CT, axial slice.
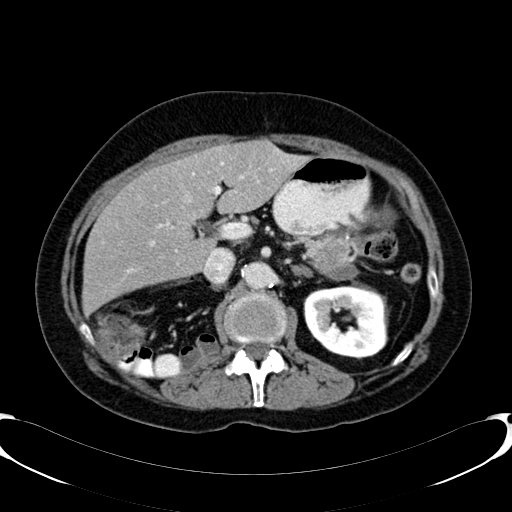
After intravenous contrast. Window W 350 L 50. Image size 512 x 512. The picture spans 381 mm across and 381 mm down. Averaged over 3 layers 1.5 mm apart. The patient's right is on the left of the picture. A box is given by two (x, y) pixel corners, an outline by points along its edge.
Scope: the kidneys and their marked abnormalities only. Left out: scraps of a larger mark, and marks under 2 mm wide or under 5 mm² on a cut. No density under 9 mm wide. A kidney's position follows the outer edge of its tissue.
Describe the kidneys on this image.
The right kidney is absent. Left kidney (303, 284)-(389, 359); the slice crosses its upper pole.
No focal abnormality is marked in the left kidney on this image.